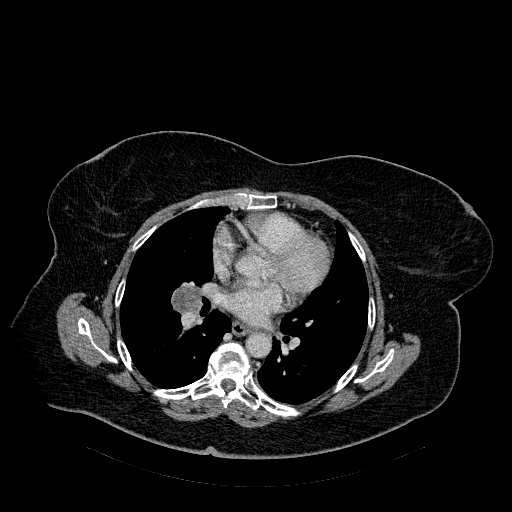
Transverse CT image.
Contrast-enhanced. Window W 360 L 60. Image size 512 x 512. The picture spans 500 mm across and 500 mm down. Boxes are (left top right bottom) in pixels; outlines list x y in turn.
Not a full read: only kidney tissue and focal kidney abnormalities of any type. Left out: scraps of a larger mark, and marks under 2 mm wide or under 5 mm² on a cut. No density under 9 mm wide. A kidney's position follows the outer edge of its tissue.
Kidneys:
No kidney is on this slice, which lies about 13 cm above the level of the kidneys.